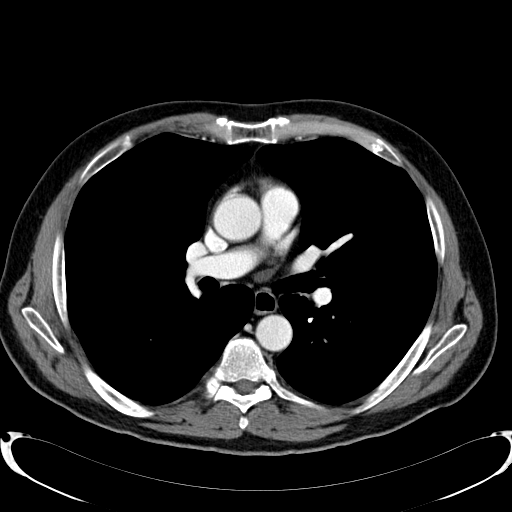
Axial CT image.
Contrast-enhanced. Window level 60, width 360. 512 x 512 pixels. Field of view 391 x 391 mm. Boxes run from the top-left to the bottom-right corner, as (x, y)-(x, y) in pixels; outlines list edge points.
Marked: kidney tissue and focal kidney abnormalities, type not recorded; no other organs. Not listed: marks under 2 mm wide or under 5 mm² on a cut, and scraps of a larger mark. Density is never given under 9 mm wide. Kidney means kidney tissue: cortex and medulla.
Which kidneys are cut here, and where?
This slice is roughly 17 cm above the level of the kidney and shows no kidney.
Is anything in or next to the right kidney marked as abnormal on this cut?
No.
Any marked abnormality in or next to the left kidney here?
No.